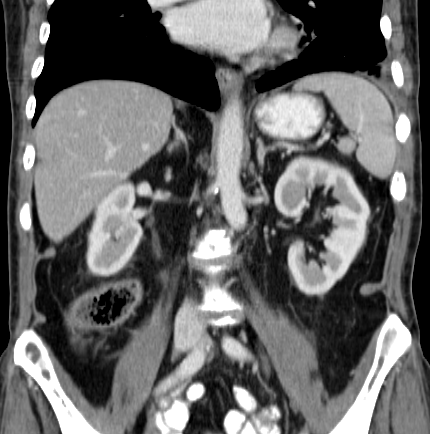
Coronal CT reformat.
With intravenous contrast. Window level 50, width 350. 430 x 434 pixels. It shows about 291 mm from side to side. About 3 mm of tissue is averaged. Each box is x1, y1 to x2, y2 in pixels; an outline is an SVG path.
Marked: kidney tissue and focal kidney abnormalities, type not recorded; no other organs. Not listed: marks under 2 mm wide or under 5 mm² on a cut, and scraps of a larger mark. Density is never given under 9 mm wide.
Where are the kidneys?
The right renal parenchyma is at x1=85 y1=181 x2=144 y2=279. Left kidney x1=273 y1=157 x2=372 y2=300.
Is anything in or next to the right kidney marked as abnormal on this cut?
No. No focal abnormality is marked in the right kidney on this image.
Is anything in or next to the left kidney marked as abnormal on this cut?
No. No abnormality is recorded in the left kidney on this cut.